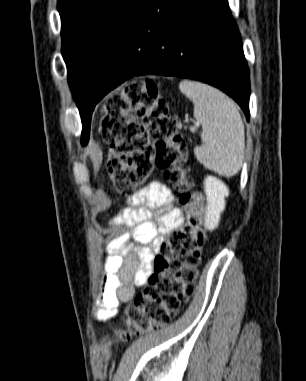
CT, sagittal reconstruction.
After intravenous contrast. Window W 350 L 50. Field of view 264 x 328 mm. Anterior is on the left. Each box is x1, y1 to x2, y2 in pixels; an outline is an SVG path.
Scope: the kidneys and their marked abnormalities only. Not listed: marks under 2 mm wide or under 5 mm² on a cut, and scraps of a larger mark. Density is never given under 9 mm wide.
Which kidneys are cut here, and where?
Left kidney tissue: outline M206 176H214L216 178H219L227 185V187L230 190V195L226 200L224 212L220 217L219 225L215 230H206L203 223L205 220L206 213V196L203 188V181Z.
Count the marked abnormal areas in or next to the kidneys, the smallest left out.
None to list on this cut.